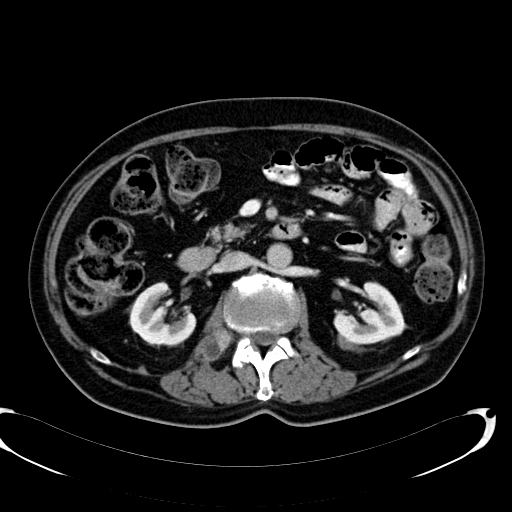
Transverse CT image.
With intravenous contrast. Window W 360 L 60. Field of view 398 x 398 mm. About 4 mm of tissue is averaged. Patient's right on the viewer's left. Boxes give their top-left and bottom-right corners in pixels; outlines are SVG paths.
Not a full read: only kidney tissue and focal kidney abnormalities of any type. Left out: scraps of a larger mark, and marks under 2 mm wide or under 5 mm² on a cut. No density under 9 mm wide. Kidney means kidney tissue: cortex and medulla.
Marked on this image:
Right kidney tissue: x1=127 y1=281 x2=198 y2=348, at the level of its interpolar region. Left kidney tissue: outline M371 282H377L381 284L393 295L403 314L405 328L403 332L399 335L371 344H357L351 342L344 336L339 334L335 328L334 318L336 314L340 312L342 314H345L347 317H354L361 325L365 324L366 323L361 317L362 312L367 309H374L377 311L379 310H377L376 304L371 300L364 288L365 283Z; the slice crosses its interpolar region.
Lesion of the left kidney, at x1=336 y1=334 x2=352 y2=351; only its edge is cut here.
No focal abnormality is marked in the right kidney on this image.